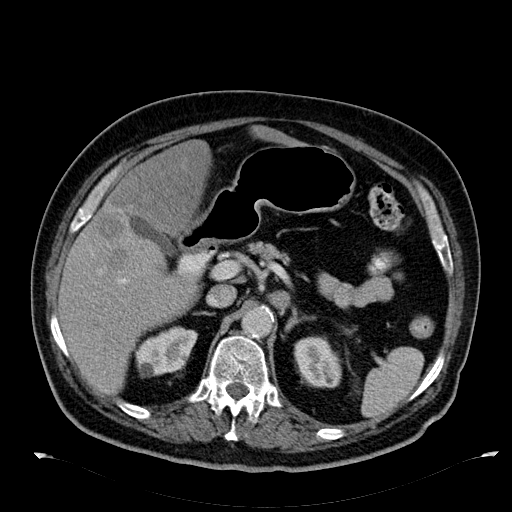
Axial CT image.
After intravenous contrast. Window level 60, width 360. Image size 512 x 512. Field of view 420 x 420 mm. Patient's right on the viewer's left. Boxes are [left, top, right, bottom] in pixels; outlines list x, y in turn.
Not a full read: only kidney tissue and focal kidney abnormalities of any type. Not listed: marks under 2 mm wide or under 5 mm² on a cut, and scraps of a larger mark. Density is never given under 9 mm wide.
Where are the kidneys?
Right kidney tissue: outline [173, 328, 194, 330, 197, 335, 193, 349, 191, 350, 188, 360, 184, 366, 178, 369, 177, 371, 168, 371, 155, 375, 154, 369, 149, 363, 144, 363, 137, 369, 135, 365, 136, 354, 140, 346, 146, 340, 155, 338, 161, 333, 165, 333]; the slice crosses its upper pole. Left kidney [293, 336, 343, 390], cut through its upper pole.
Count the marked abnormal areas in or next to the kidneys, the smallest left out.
Two.
- 14 x 14 mm lesion of the right kidney, posterolateral part, at [137, 362, 155, 380]; attenuation near 10 HU, near water density.
- The left kidney has a lesion of 5 x 4 mm, posterolateral part, at [325, 378, 333, 385].